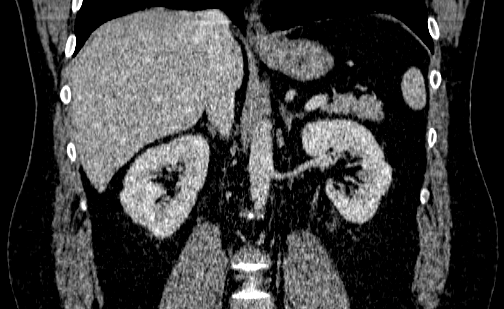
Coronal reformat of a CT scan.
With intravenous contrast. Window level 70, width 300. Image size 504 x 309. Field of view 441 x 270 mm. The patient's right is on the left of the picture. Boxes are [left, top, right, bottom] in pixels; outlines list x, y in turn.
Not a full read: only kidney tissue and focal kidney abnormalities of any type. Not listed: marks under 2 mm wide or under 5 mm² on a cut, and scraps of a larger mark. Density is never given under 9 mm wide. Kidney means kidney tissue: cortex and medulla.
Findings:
Right kidney tissue: outline [184, 135, 200, 135, 207, 141, 209, 149, 209, 163, 206, 178, 205, 182, 197, 193, 197, 199, 192, 207, 192, 210, 190, 211, 183, 223, 173, 233, 166, 237, 161, 237, 153, 233, 151, 230, 130, 216, 126, 208, 121, 204, 120, 192, 125, 186, 124, 180, 131, 165, 139, 156, 152, 147, 156, 147, 160, 144, 167, 144, 169, 141, 172, 141, 177, 137, 182, 137]. Left kidney tissue: outline [313, 122, 357, 123, 375, 139, 381, 149, 386, 164, 393, 172, 390, 180, 391, 183, 385, 191, 374, 213, 370, 218, 362, 223, 351, 223, 339, 211, 330, 199, 326, 190, 327, 182, 337, 182, 344, 195, 347, 197, 352, 195, 362, 181, 361, 161, 355, 158, 345, 158, 343, 156, 340, 156, 334, 151, 334, 149, 332, 146, 327, 151, 320, 154, 312, 154, 306, 151, 304, 149, 304, 142, 302, 137, 306, 125, 308, 123].
Right renal focal abnormality, at [153, 213, 159, 220]; smaller than 5 mm in this plane.